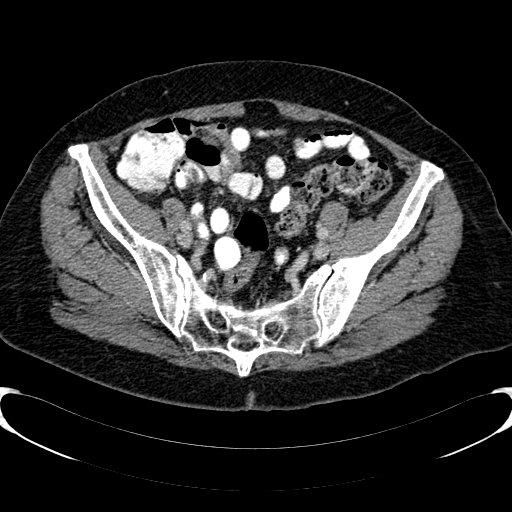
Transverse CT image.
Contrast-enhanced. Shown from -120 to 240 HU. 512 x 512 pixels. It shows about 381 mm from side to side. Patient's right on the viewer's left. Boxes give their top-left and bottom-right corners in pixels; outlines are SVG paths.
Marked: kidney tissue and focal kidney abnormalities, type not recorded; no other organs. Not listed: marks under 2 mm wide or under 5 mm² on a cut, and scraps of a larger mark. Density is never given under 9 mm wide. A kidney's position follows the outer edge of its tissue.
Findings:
The slice lies below the level of the kidneys, by about 6 cm; no kidney tissue is cut.